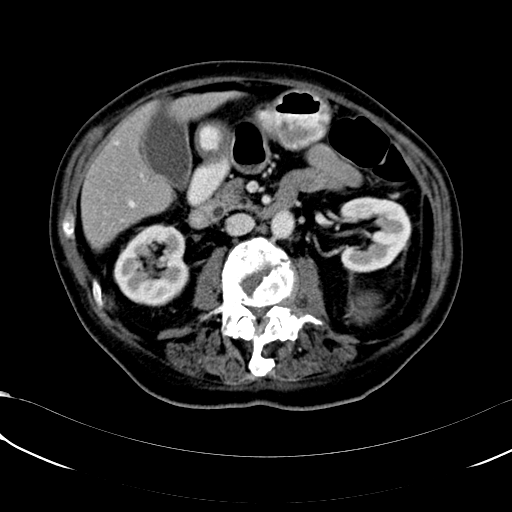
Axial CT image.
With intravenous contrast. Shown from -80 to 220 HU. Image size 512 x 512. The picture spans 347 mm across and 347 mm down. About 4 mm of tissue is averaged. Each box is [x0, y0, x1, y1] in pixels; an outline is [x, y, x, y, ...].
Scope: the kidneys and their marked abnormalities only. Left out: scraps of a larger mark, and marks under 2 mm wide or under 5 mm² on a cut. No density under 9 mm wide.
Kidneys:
Right kidney tissue: outline [156, 224, 174, 227, 183, 236, 185, 243, 185, 252, 183, 253, 183, 263, 187, 269, 187, 282, 183, 289, 173, 300, 166, 302, 162, 305, 148, 305, 143, 304, 142, 302, 136, 302, 131, 300, 121, 291, 120, 286, 115, 280, 115, 264, 118, 258, 120, 257, 121, 252, 127, 247, 128, 243, 132, 241, 140, 232, 147, 229, 148, 227, 155, 226]. Left kidney tissue: outline [359, 198, 388, 199, 400, 205, 406, 211, 407, 216, 409, 217, 411, 225, 411, 236, 406, 244, 406, 248, 395, 258, 395, 260, 392, 262, 390, 266, 385, 267, 384, 269, 372, 271, 351, 271, 348, 270, 342, 264, 341, 251, 343, 250, 341, 248, 344, 246, 354, 246, 355, 248, 365, 249, 372, 242, 372, 239, 370, 236, 373, 233, 379, 231, 379, 228, 376, 226, 375, 223, 376, 219, 374, 217, 354, 219, 344, 217, 341, 214, 342, 205, 352, 201, 353, 199].
The left kidney has a focal lesion of 22 mm, posterior part, at [347, 293, 380, 323]; on this cut it lies apart from the kidney tissue, which it reaches on other slices; mean about 25 HU.
No focal lesion is recorded in the right kidney on this cut.